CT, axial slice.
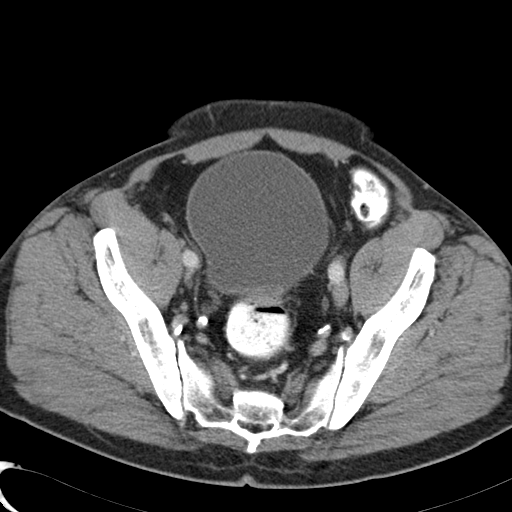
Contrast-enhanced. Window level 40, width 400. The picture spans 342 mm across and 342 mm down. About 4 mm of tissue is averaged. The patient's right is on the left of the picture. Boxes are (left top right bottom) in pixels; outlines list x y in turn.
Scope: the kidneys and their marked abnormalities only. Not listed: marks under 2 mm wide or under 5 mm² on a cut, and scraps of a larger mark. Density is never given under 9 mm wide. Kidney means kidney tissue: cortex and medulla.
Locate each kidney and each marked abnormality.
The slice lies below the level of the kidneys, by about 9 cm; no kidney tissue is cut.